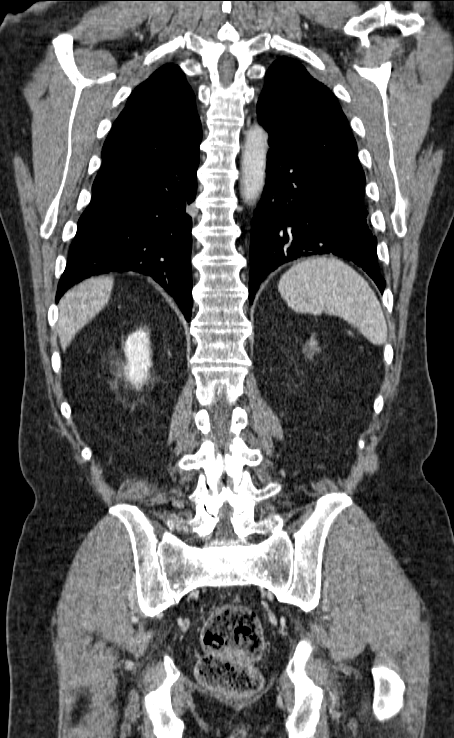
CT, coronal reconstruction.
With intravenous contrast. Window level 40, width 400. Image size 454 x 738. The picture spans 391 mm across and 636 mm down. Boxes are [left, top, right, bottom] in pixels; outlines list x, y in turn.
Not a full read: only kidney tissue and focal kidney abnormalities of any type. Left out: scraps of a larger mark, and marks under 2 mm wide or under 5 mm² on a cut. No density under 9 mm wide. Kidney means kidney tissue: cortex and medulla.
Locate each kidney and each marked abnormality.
Right kidney [122, 327, 154, 390]. Left kidney tissue: [305, 338, 320, 352].
No lesion is recorded in either kidney on this cut.